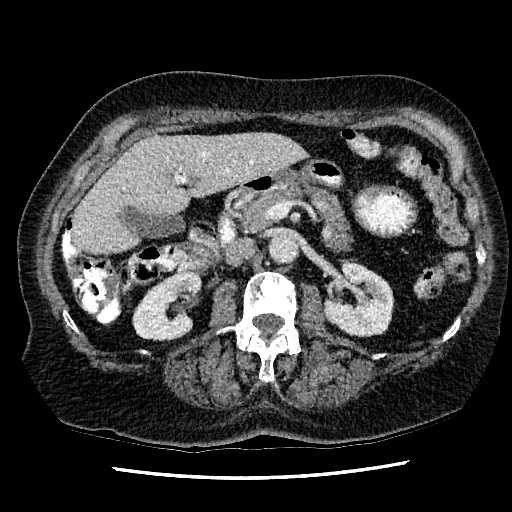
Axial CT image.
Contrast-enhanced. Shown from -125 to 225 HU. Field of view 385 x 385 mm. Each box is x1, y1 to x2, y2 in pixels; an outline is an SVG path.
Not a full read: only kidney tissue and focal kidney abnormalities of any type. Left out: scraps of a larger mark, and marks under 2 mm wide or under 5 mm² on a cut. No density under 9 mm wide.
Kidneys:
Right kidney tissue: outline M179 272L197 273L201 279L202 287L197 293L187 291L177 294L175 300L169 304L166 310L167 317L169 319H174L179 315H185L187 317L189 316L193 320L191 331L174 340H153L145 339L138 336L133 327V315L138 304L145 294L156 284Z. Left kidney tissue: outline M349 263L362 265L370 269L389 285L391 293H393V310L390 322L381 334L371 336H353L337 326L336 324L332 323L325 314L324 306L327 300H333L337 303L346 304L353 307H358L361 302H367L371 299L370 294L367 292V289L363 285L353 282L350 278H347L344 275L343 265Z; the slice crosses its mid portion.
No focal abnormality is marked in either kidney on this image.